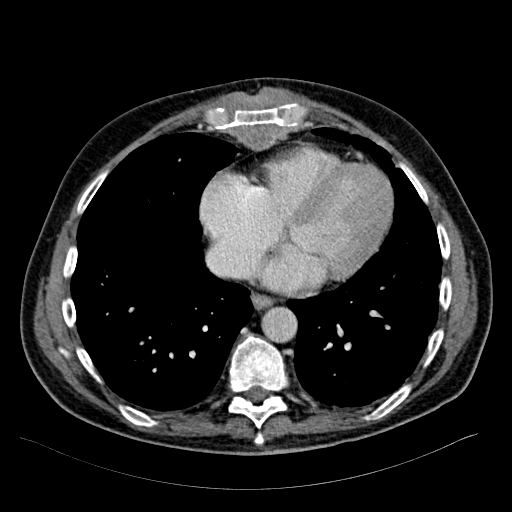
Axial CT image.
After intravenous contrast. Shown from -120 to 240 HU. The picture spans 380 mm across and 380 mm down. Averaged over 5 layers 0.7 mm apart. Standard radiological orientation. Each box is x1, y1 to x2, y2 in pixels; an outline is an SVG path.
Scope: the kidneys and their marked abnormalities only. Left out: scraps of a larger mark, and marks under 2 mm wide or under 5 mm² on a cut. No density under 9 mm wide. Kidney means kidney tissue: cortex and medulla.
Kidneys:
The slice lies above the level of the kidneys, by roughly 8 cm; no kidney tissue is cut.